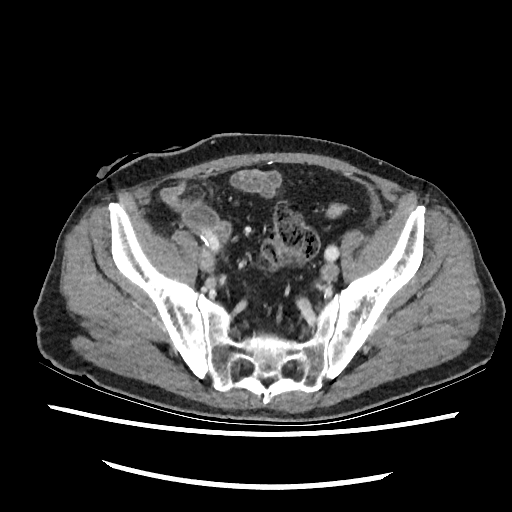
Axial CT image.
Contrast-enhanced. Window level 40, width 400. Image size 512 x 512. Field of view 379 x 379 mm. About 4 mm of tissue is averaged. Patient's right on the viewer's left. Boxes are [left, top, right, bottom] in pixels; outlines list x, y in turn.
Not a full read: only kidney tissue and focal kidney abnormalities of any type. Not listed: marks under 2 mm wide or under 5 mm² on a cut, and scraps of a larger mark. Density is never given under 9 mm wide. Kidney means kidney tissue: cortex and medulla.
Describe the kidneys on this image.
This slice is roughly 12 cm below the level of the kidneys and shows no kidney.